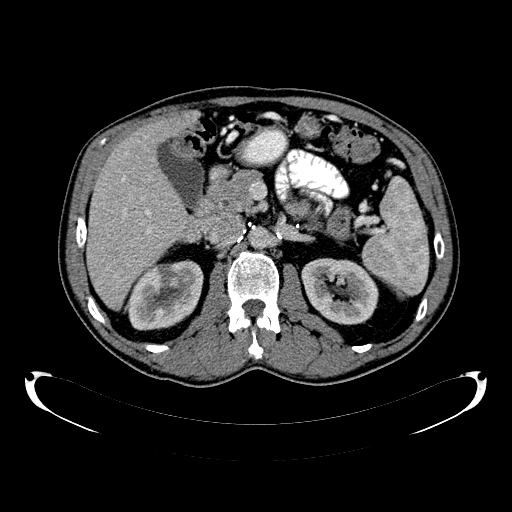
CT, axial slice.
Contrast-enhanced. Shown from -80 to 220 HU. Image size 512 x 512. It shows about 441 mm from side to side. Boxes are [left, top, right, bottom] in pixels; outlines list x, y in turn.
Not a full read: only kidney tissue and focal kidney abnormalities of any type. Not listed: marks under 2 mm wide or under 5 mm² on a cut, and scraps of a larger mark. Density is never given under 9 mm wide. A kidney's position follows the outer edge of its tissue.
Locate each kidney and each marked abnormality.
Right kidney tissue: outline [182, 261, 193, 261, 201, 268, 203, 273, 201, 295, 194, 310, 189, 315, 184, 317, 180, 322, 171, 326, 160, 327, 159, 329, 146, 330, 140, 330, 132, 326, 127, 307, 132, 290, 134, 289, 140, 277, 152, 267, 159, 265, 160, 268, 157, 270, 160, 271, 158, 273, 160, 275, 172, 276, 174, 274, 174, 270, 170, 265, 177, 264, 178, 262]; the slice crosses its upper third. Left kidney tissue: outline [317, 259, 353, 261, 357, 265, 365, 269, 367, 273, 372, 277, 378, 290, 378, 300, 373, 315, 366, 322, 360, 324, 340, 324, 332, 322, 331, 320, 320, 315, 320, 313, 313, 308, 309, 301, 307, 292, 305, 291, 302, 271, 305, 265].
15 x 10 mm focal lesion of the right kidney, anterior part, at [156, 265, 175, 277]; mean about 50 HU, hypodense to the adjacent parenchyma (95 HU).
No focal lesion is recorded in the left kidney on this cut.